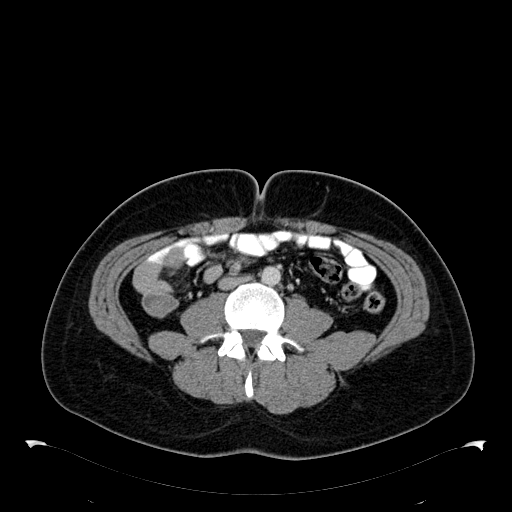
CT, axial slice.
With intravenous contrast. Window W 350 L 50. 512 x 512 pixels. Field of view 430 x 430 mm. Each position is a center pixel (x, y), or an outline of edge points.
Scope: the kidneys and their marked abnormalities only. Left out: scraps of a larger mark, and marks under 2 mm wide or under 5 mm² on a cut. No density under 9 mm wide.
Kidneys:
No kidney is on this slice, which lies less than 3 cm below the level of the kidneys.